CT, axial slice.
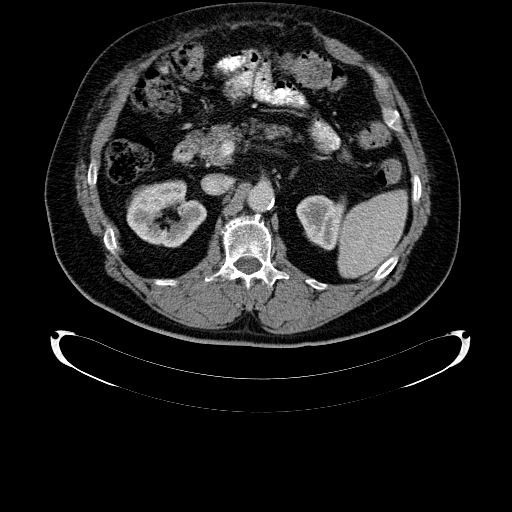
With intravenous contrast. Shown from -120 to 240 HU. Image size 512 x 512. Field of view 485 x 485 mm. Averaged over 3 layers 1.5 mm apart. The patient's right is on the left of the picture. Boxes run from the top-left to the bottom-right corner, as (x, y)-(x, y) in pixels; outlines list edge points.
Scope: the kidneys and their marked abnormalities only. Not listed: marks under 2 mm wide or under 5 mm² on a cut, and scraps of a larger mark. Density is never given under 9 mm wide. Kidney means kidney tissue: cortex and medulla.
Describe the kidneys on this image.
Right kidney (126, 179)-(209, 249). Left kidney tissue: (295, 193)-(346, 252), cut through its upper pole.
The left kidney shows no marked abnormality here.